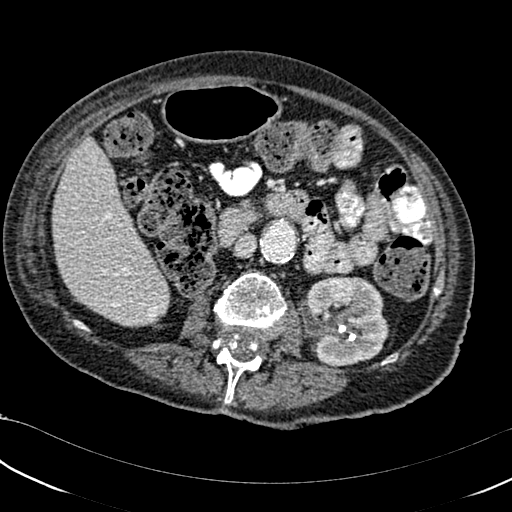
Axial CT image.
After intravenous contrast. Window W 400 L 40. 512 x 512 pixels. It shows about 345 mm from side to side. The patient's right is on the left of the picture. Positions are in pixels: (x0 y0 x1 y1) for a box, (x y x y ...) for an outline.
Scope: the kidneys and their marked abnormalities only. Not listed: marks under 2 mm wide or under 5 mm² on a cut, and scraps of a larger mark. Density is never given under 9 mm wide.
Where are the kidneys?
The right renal fossa holds no kidney. The left renal parenchyma is at (306 275 390 369).
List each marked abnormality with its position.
The left kidney shows no marked focal lesion here.